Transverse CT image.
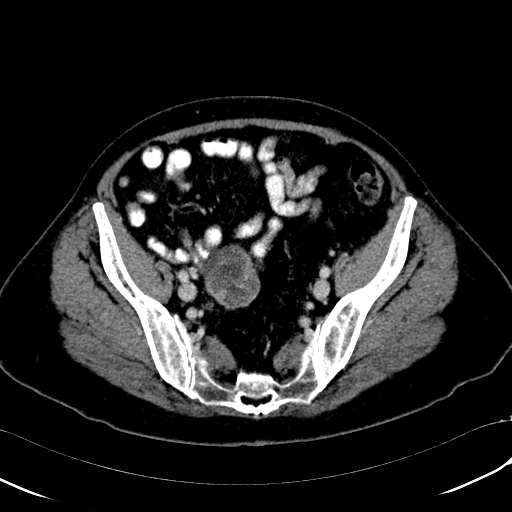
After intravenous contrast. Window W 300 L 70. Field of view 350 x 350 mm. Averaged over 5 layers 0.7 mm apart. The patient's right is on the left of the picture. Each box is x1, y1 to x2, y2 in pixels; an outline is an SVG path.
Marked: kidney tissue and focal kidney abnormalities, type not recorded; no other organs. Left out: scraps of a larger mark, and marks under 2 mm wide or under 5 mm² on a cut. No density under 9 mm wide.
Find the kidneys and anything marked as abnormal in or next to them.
This slice is roughly 9 cm below the level of the kidneys and shows no kidney.